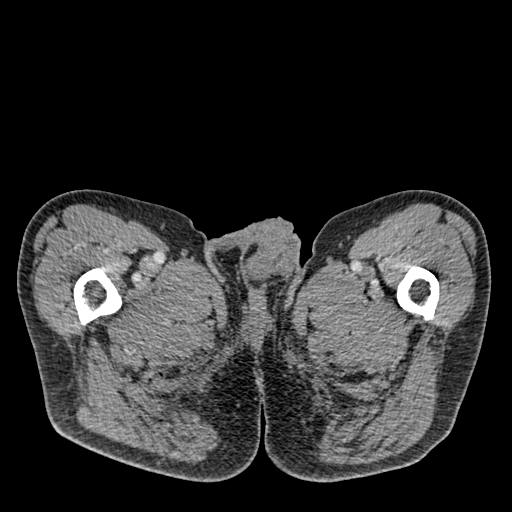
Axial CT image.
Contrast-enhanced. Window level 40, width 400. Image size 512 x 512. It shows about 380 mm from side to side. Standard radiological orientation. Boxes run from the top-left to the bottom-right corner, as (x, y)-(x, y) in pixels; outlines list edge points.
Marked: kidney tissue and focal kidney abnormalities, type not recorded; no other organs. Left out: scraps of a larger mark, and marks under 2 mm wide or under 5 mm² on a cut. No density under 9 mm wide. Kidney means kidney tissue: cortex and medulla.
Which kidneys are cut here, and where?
No kidney is on this slice, which lies roughly 24 cm below the level of the kidney.
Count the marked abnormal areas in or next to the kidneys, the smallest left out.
None.